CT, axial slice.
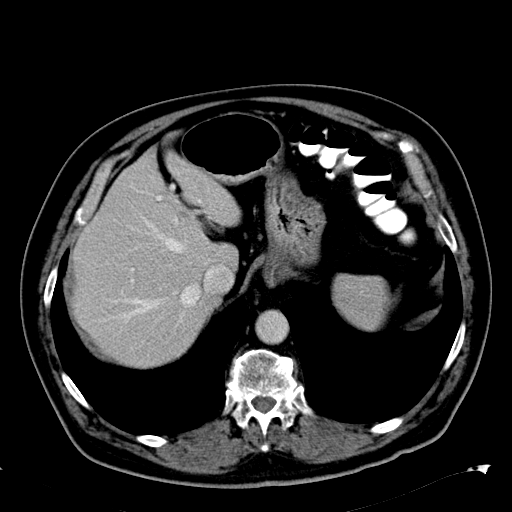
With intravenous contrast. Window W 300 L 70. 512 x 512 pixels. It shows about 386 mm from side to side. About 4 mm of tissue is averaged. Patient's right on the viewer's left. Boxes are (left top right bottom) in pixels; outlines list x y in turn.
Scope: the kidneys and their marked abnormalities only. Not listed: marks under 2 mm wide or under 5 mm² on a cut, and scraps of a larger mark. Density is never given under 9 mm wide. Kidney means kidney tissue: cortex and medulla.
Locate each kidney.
No kidney is on this slice, which lies roughly 5 cm above the level of the kidney.
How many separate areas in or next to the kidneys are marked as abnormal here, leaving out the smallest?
None.